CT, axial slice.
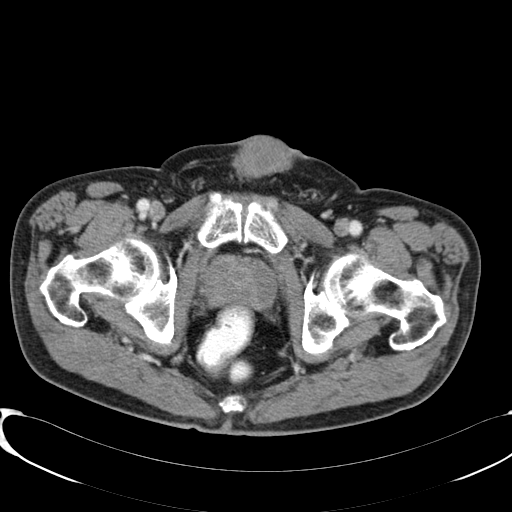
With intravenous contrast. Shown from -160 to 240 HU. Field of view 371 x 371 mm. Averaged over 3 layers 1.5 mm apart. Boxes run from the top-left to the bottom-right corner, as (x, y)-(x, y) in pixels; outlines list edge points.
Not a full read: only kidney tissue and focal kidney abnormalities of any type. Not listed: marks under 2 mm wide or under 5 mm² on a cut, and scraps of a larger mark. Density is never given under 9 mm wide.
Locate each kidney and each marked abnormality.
This slice is roughly 20 cm below the level of the kidneys and shows no kidney.